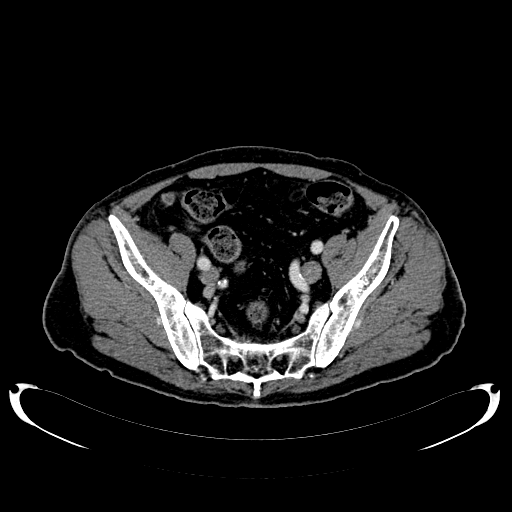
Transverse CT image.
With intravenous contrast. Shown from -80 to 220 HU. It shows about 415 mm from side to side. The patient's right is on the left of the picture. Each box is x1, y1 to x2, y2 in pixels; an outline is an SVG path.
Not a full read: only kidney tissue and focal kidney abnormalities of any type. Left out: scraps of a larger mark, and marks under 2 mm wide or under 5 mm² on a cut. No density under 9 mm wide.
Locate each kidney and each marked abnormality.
The slice lies below the level of the kidneys, by roughly 11 cm; no kidney tissue is cut.